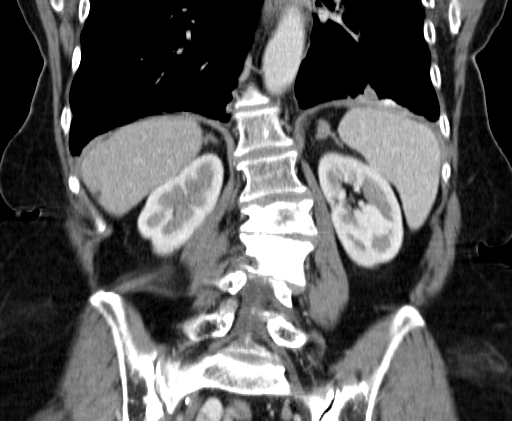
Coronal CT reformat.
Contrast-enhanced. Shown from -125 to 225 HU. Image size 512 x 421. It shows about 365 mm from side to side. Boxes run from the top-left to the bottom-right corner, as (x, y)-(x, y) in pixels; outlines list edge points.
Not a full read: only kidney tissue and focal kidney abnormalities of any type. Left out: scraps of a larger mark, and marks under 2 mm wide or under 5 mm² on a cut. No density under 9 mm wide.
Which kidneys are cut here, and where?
Right kidney tissue: (136, 152)-(225, 256). The left renal parenchyma is at (316, 151)-(405, 269).
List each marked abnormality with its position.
No abnormality is recorded in either kidney on this cut.